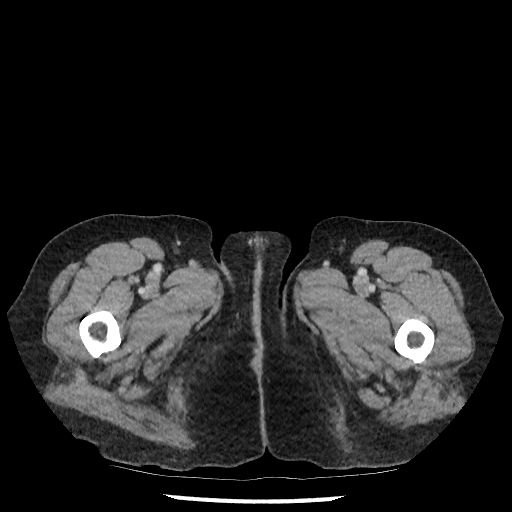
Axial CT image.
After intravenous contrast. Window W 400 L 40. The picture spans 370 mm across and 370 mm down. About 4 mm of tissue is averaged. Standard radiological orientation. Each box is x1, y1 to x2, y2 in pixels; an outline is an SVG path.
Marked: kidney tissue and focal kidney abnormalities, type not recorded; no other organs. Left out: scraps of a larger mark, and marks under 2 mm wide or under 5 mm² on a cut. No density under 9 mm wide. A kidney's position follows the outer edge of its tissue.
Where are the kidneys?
The slice lies below the level of the kidneys, by roughly 22 cm; no kidney tissue is cut.
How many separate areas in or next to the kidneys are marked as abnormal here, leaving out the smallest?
None.